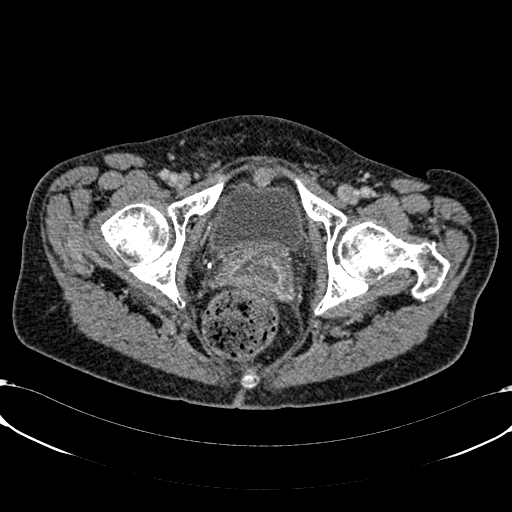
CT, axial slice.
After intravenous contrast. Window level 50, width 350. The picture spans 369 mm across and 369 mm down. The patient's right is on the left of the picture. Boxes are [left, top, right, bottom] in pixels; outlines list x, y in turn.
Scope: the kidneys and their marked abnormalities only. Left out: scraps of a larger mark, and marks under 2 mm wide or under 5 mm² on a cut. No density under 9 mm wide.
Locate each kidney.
This slice is roughly 17 cm below the level of the kidneys and shows no kidney.
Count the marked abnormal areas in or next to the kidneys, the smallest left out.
None.